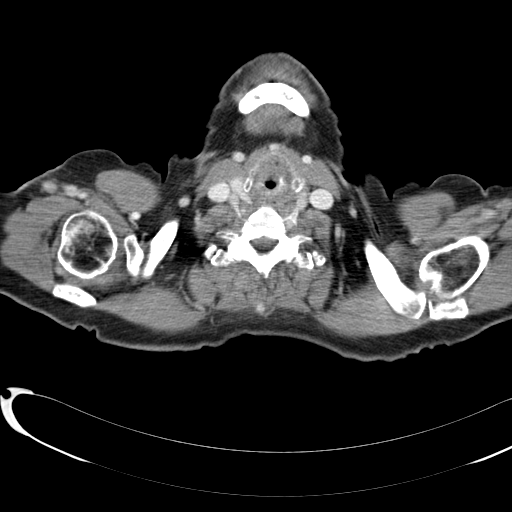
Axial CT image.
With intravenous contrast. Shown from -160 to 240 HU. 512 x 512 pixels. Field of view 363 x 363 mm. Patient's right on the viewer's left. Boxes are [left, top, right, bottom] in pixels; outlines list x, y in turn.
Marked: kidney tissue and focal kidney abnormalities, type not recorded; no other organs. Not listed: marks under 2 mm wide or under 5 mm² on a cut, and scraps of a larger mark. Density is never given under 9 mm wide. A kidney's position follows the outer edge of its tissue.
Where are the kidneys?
No kidney is on this slice, which lies about 27 cm above the level of the kidneys.
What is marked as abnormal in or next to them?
None.